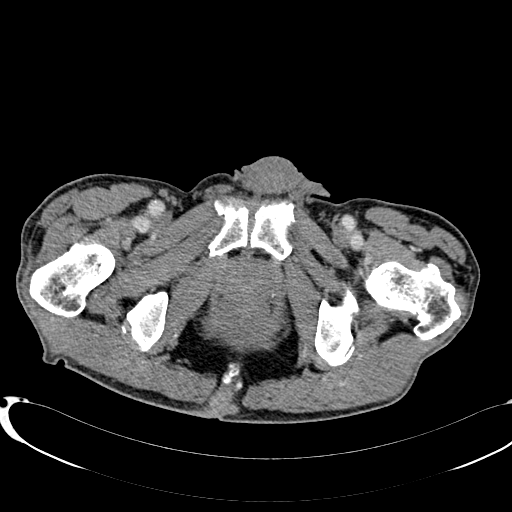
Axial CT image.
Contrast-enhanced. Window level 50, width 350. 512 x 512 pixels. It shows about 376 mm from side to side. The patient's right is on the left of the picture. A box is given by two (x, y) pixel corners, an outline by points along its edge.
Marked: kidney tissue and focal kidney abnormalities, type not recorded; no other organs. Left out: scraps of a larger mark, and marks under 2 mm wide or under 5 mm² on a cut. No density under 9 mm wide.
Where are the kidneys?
The slice lies below the level of the kidneys, by roughly 21 cm; no kidney tissue is cut.
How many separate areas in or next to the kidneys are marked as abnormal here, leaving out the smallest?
None.